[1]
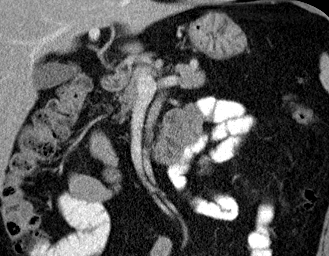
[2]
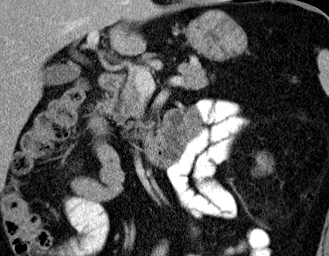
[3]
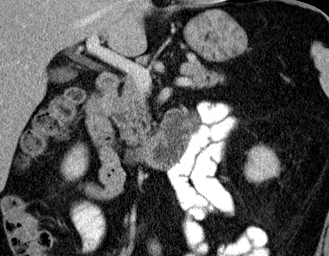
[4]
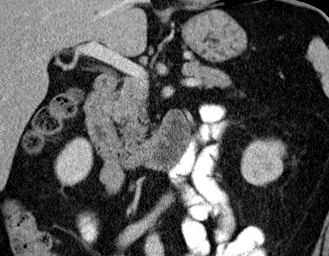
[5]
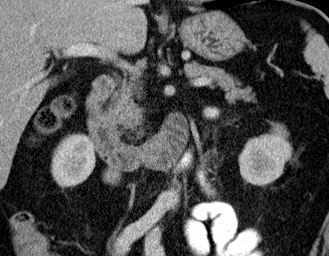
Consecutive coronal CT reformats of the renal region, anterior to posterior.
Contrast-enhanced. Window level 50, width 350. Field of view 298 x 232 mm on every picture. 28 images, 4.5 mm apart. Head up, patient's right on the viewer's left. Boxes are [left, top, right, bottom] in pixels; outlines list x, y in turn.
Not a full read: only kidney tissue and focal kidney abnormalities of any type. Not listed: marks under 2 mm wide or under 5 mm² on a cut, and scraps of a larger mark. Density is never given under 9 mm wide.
The left kidney comes into view on image 2. Right kidney: first seen on image 3. Images 1 to 5: no focal abnormality recorded.
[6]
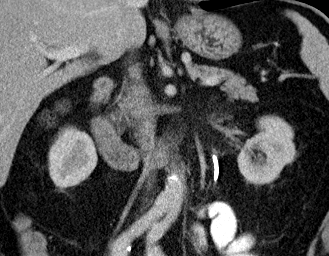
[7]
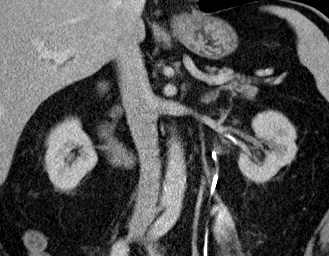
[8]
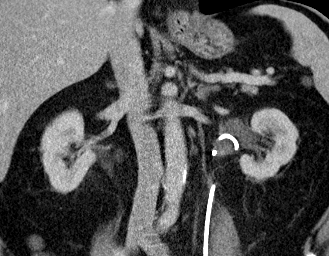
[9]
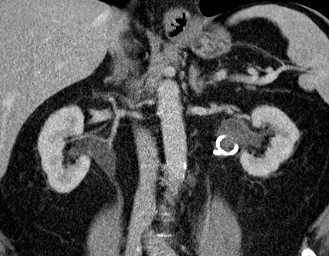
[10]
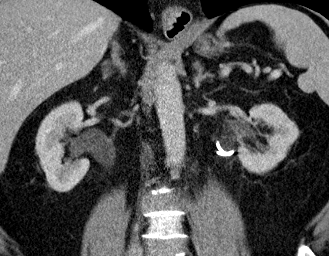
Image 6: right kidney [46, 125, 99, 189] and left kidney [236, 113, 298, 186]. No focal abnormality is marked on images 6 to 10.
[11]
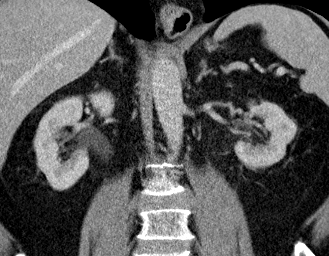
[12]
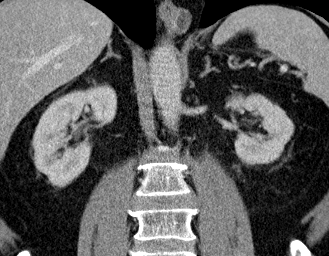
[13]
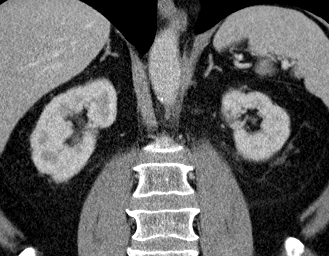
On image 13, right kidney [29, 77, 119, 184] and left kidney [220, 88, 292, 162]. Images 11 to 13: no focal abnormality recorded.
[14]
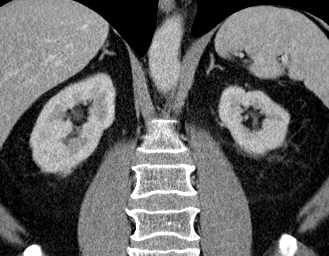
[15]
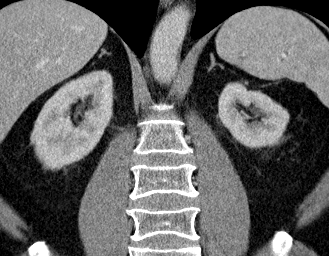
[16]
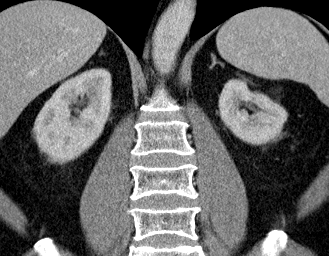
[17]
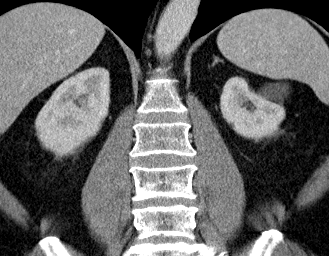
On image 17, right kidney [33, 65, 113, 158] and left kidney outline [233, 77, 240, 77, 247, 81, 249, 88, 258, 95, 275, 103, 283, 105, 284, 117, 276, 132, 267, 137, 248, 139, 238, 134, 225, 119, 221, 110, 221, 104, 219, 98, 223, 92, 223, 88, 226, 82]. The left kidney shows a focal abnormality that goes on past image 17.
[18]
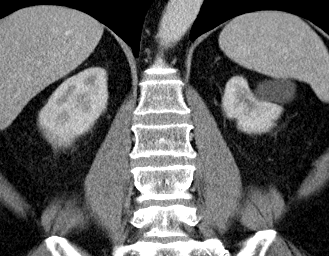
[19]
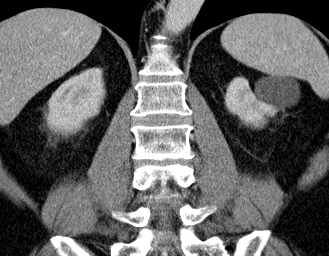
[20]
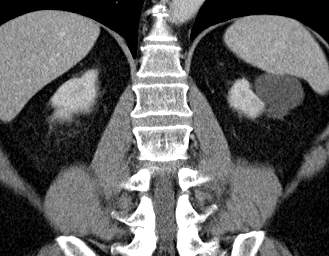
Image 18: right kidney [37, 65, 110, 150] and left kidney outline [234, 76, 244, 77, 250, 89, 259, 99, 280, 105, 282, 107, 281, 116, 277, 124, 270, 131, 260, 134, 248, 134, 239, 129, 235, 122, 227, 117, 223, 110, 222, 97, 227, 82]. A focal abnormality on the left continues beyond image 20.
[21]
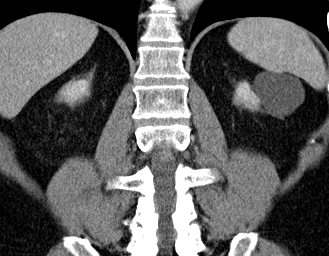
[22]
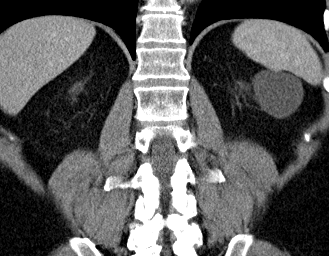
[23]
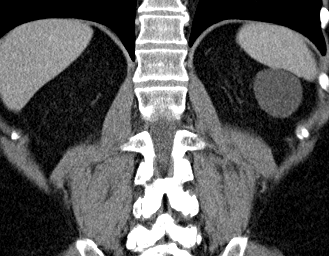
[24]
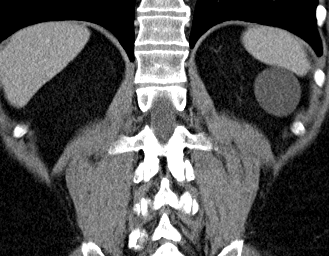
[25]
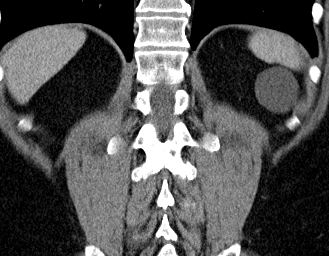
A focal abnormality on the left continues beyond image 25. Left kidney: last seen on image 21. The right kidney ends on image 21.
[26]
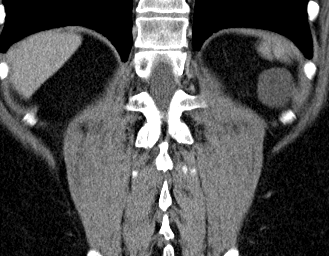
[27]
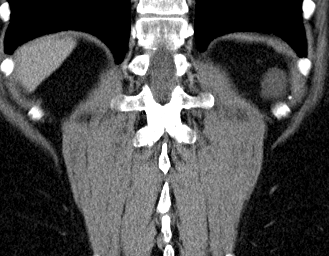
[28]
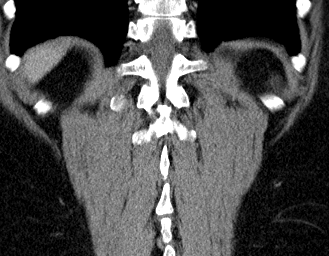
Focal abnormality of the left kidney, 48 x 43 mm, on images 17 to 28, widest on image 22 at outline [269, 69, 275, 71, 287, 70, 292, 72, 298, 77, 302, 85, 303, 96, 301, 103, 293, 113, 282, 119, 276, 118, 264, 111, 255, 96, 253, 80, 256, 75, 261, 71]; attenuation near 0 HU, close to water in density.
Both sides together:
The right kidney measures about 13 cm from pole to pole (tissue volume about 210 mL), with no marked focal abnormalities.
The left kidney has about 150 mL of tissue and one marked focal abnormality.